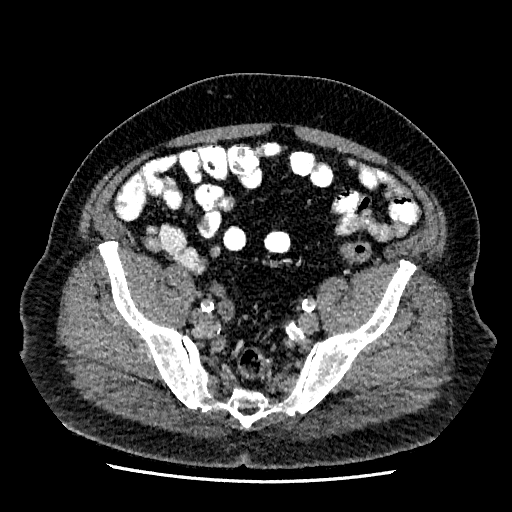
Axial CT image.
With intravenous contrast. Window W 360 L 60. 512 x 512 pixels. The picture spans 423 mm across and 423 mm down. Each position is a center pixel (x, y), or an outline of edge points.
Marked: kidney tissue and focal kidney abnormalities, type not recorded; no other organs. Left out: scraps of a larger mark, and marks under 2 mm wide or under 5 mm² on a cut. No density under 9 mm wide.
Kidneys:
No kidney is on this slice, which lies about 7 cm below the level of the kidneys.